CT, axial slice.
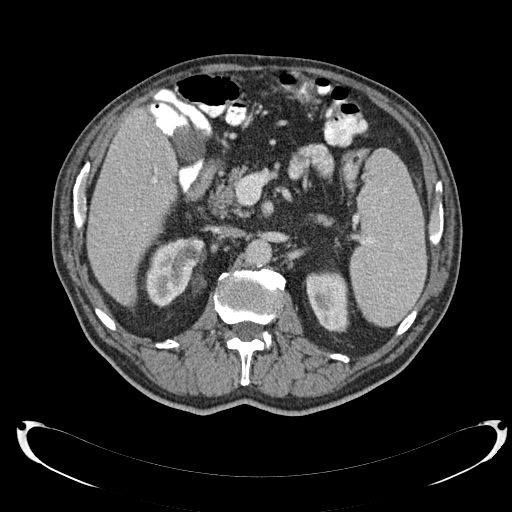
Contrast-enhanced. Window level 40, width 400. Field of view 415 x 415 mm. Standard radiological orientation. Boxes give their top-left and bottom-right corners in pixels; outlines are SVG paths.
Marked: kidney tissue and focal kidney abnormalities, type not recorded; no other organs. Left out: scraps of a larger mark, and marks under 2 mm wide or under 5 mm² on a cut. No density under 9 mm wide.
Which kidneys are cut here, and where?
Right kidney tissue: outline M179 239L200 240L206 245V252L203 250L201 252L199 264L193 270L189 283L183 292L167 305L159 306L150 299L147 293L146 282L150 265L154 255L164 244L171 243Z, at the level of its upper pole. Left kidney x1=304 y1=271 x2=350 y2=334, cut through its upper pole.
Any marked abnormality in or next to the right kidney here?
Yes. 1.1 x 0.9 cm focal abnormality of the right kidney, anteromedial part, at x1=183 y1=247 x2=198 y2=260; mean about 30 HU, lower than the kidney tissue beside it (about 90 HU). Focal abnormality of the right kidney, posteromedial part, 1.7 x 1.2 cm, at x1=191 y1=273 x2=208 y2=296; about -5 HU inside, hypodense to the adjacent parenchyma (140 HU). Focal abnormality of the right kidney, 1.0 x 0.5 cm, at x1=198 y1=249 x2=207 y2=264.
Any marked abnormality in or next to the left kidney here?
None to list on this cut.